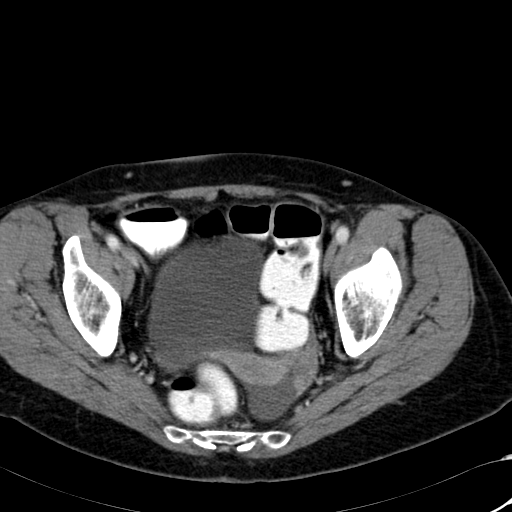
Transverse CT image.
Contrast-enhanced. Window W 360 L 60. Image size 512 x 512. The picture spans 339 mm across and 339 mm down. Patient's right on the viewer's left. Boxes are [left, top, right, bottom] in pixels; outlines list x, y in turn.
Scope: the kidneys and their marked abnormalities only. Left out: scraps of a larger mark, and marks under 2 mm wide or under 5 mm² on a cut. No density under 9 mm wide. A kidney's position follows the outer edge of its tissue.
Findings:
The slice lies below the level of the kidney, by roughly 13 cm; no kidney tissue is cut.